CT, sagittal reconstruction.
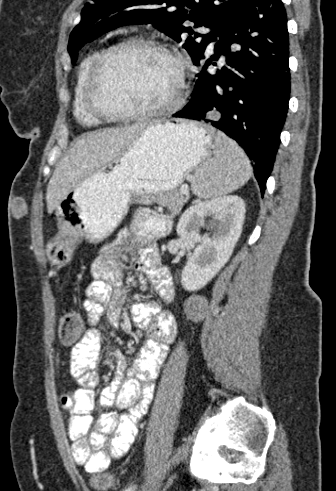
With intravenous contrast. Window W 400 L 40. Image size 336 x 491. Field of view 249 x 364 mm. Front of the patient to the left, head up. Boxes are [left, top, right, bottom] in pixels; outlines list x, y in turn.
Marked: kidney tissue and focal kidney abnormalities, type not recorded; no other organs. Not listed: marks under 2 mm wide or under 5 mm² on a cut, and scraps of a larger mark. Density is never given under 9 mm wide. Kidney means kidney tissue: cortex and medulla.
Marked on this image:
The left renal parenchyma is at [175, 193, 247, 292].
No focal abnormality is marked in the left kidney on this image.